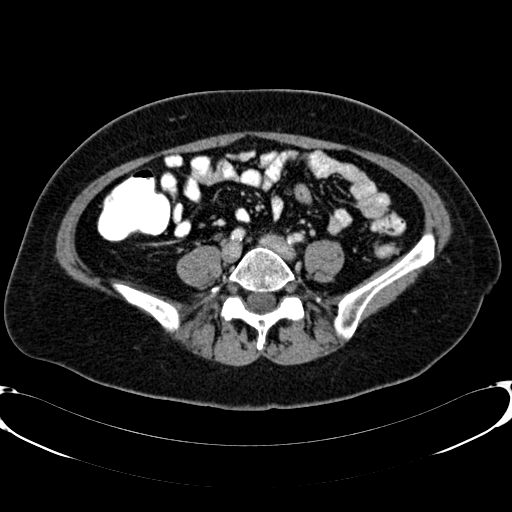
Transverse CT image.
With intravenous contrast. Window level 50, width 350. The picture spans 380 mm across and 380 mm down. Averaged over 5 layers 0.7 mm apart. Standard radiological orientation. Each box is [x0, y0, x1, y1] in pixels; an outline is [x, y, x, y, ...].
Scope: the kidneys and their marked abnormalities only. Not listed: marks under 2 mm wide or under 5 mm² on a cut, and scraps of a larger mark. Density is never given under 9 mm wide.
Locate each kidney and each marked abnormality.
The slice lies below the level of the kidney, by less than 3 cm; no kidney tissue is cut.